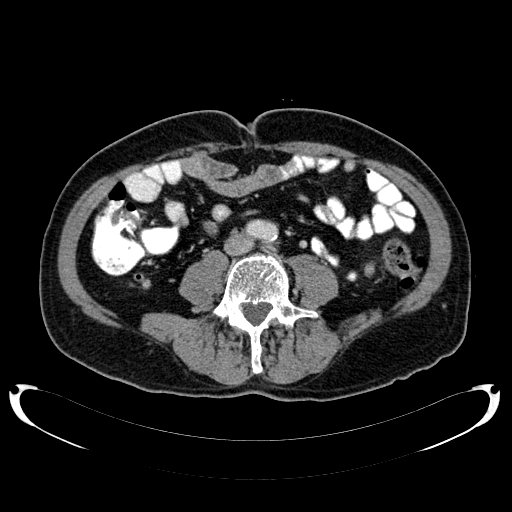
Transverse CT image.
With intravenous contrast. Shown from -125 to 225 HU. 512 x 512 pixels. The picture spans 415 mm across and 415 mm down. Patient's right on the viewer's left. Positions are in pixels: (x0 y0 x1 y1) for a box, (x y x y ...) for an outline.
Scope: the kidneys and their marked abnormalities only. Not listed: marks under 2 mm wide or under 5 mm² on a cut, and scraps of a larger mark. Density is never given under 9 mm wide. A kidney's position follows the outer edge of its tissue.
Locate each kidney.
The slice lies below the level of the kidneys, by less than 3 cm; no kidney tissue is cut.
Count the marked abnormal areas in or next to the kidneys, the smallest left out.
None.